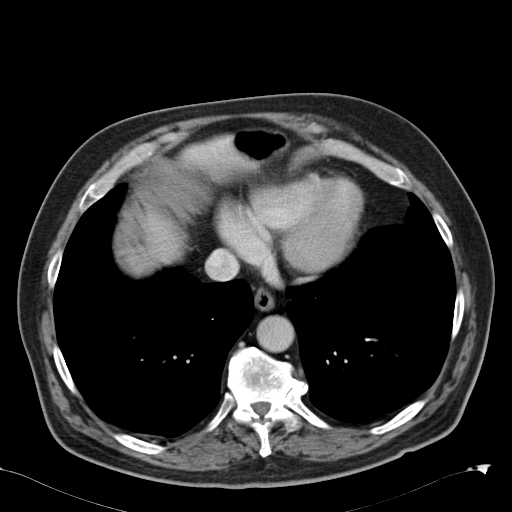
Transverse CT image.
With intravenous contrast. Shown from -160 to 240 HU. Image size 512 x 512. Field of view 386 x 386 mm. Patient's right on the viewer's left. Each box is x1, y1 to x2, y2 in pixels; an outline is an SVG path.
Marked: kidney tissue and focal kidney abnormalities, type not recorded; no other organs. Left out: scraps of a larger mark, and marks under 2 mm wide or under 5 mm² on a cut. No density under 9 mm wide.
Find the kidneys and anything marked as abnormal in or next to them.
The slice lies above the level of the kidney, by about 9 cm; no kidney tissue is cut.